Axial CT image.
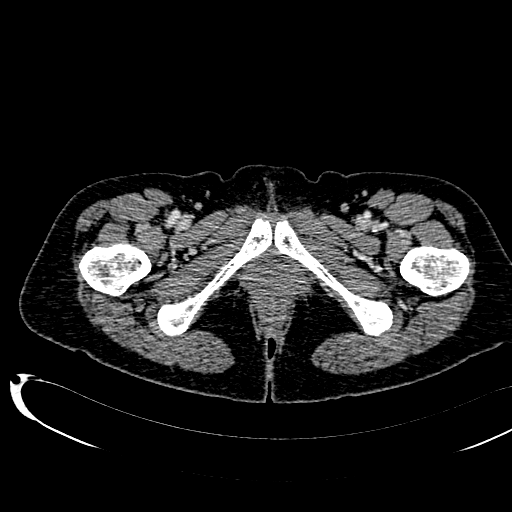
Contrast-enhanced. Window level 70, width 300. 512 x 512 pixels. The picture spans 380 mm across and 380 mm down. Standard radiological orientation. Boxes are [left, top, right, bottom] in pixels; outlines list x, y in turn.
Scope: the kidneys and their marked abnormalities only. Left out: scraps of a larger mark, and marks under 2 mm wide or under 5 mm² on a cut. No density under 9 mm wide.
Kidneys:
The slice lies below the level of the kidneys, by about 21 cm; no kidney tissue is cut.